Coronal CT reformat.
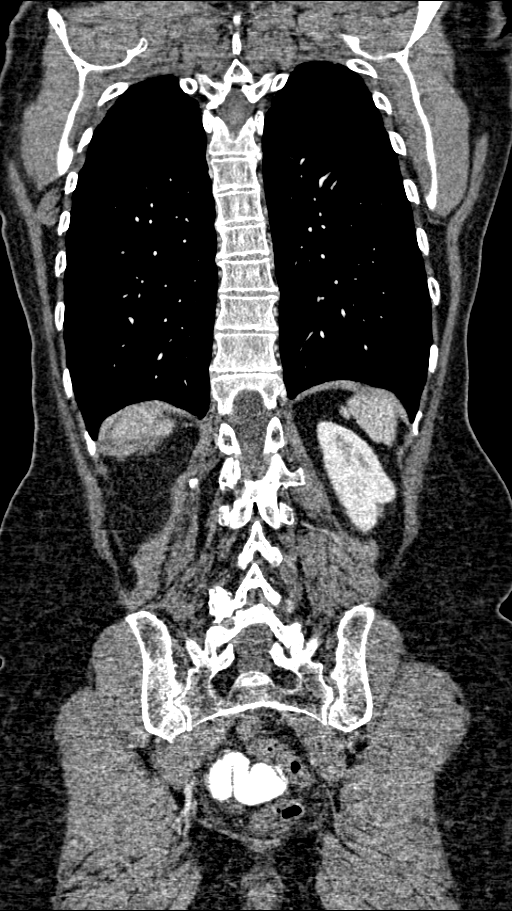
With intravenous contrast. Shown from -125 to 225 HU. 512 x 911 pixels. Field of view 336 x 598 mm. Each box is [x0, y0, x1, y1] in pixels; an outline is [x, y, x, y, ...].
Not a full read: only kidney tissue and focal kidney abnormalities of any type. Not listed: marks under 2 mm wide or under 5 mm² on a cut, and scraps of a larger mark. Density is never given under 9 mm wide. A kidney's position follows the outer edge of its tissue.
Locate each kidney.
The right kidney is not seen on this cut. Left kidney [315, 420, 397, 532].
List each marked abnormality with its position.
No focal lesion is recorded in the left kidney on this cut.